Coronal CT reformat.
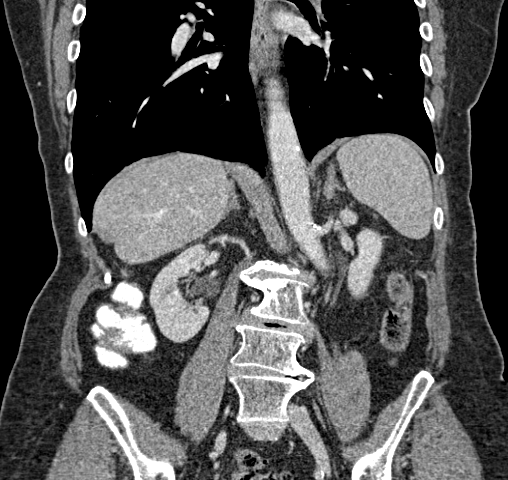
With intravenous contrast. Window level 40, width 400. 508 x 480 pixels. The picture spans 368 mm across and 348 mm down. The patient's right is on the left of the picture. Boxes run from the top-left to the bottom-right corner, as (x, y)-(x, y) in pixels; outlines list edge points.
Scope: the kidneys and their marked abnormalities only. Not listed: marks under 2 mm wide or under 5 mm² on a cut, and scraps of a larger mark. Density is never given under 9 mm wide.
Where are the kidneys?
Right kidney tissue: outline (196, 244) (205, 245) (208, 253) (206, 256) (206, 260) (200, 267) (193, 270) (182, 278) (182, 283) (179, 286) (180, 290) (184, 296) (184, 306) (182, 307) (186, 310) (193, 310) (197, 308) (199, 305) (203, 305) (207, 307) (209, 311) (209, 317) (197, 335) (186, 342) (172, 343) (162, 334) (156, 323) (155, 315) (149, 297) (151, 294) (151, 285) (160, 271) (173, 259) (178, 256) (184, 249). Left kidney tissue: outline (365, 229) (375, 232) (382, 241) (383, 246) (386, 248) (380, 257) (380, 262) (378, 266) (369, 278) (368, 288) (366, 292) (362, 296) (355, 297) (350, 292) (348, 286) (349, 269) (351, 260) (355, 259) (358, 256) (357, 237).
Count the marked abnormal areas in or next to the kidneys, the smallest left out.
None.
No focal abnormality is marked in either kidney on this image.